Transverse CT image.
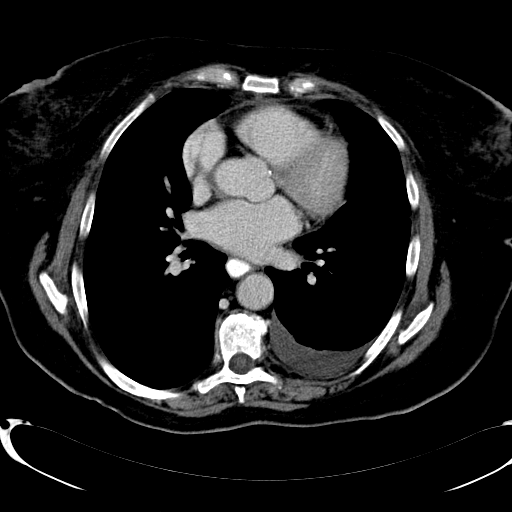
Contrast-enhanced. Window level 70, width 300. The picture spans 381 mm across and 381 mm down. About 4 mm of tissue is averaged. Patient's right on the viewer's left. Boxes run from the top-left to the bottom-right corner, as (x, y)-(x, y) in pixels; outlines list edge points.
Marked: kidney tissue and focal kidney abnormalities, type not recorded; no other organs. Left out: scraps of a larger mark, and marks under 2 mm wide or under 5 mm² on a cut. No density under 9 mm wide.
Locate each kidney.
No kidney is on this slice, which lies about 11 cm above the level of the kidneys.
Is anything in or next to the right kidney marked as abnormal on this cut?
No.
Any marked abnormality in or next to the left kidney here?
No.